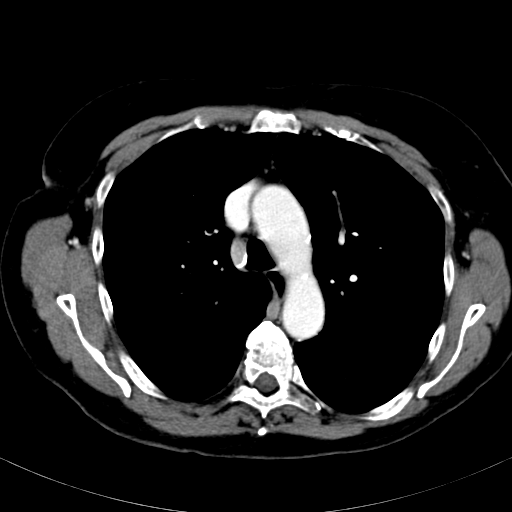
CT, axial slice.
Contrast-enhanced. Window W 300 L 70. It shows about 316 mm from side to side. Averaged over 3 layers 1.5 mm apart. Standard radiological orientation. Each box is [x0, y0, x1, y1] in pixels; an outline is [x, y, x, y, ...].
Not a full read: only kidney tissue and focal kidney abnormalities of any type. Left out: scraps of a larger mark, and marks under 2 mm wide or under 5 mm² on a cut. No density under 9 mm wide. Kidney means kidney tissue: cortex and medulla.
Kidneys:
No kidney is on this slice, which lies roughly 12 cm above the level of the kidneys.